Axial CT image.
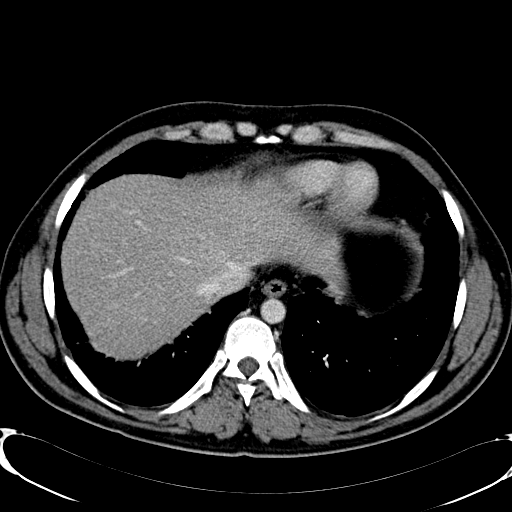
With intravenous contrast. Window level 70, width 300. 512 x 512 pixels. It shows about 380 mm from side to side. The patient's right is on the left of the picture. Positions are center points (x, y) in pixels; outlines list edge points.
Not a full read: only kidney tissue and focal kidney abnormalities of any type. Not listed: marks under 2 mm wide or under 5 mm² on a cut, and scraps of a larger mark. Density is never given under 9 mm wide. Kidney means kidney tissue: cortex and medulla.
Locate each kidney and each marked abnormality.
No kidney is on this slice, which lies roughly 5 cm above the level of the kidneys.